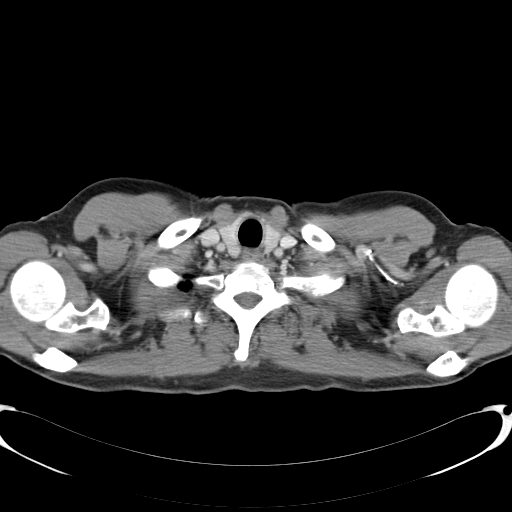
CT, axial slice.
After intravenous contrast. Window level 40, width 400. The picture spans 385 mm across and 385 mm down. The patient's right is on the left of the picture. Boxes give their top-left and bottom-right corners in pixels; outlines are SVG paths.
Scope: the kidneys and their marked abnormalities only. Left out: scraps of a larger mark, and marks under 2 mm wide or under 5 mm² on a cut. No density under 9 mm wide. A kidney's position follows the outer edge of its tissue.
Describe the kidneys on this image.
The slice lies above the level of the kidneys, by about 31 cm; no kidney tissue is cut.